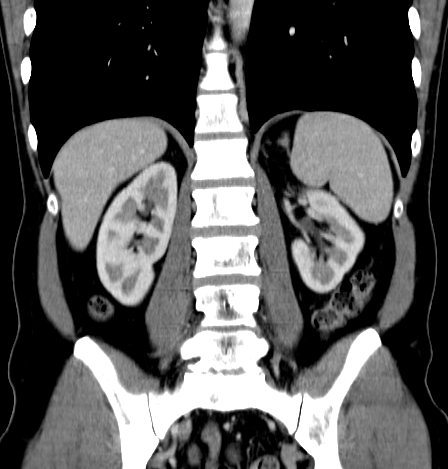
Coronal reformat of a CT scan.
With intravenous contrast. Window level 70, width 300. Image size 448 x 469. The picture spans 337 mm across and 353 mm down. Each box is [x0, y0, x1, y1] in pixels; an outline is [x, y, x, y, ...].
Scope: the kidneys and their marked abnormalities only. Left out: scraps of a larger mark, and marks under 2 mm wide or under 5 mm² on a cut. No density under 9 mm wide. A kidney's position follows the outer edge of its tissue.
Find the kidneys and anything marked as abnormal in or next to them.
The right renal parenchyma is at [95, 160, 179, 308]. Left kidney tissue: [290, 187, 367, 295].
No focal lesion is recorded in either kidney on this cut.